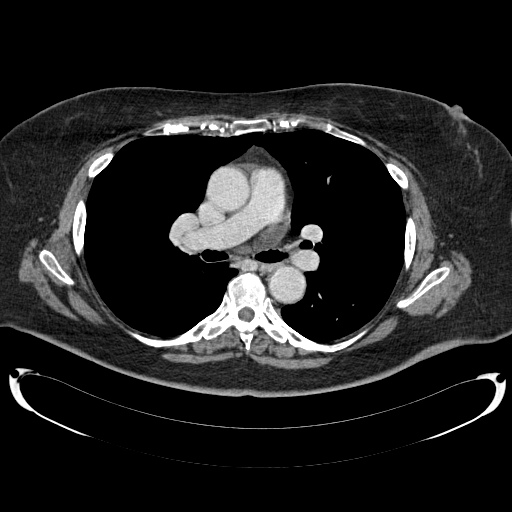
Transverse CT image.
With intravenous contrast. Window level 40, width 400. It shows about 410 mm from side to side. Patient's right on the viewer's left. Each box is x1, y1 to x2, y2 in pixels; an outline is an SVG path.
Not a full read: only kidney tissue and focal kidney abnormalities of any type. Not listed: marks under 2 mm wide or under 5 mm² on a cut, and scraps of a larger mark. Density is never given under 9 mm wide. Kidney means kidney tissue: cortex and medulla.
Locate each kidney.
This slice is roughly 20 cm above the level of the kidney and shows no kidney.
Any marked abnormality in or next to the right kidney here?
No.
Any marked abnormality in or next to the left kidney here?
No.